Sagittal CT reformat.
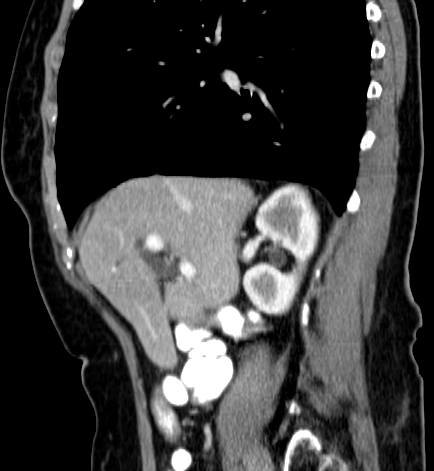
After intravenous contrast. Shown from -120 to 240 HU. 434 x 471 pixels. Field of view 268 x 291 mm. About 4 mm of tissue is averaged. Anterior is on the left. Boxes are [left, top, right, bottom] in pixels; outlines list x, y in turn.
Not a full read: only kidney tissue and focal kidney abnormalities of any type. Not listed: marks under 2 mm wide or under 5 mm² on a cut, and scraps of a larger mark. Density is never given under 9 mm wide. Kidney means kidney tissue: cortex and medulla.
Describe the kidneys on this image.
Right kidney tissue: in two parts, outline [259, 265, 271, 265, 275, 267, 282, 275, 286, 276, 289, 274, 295, 274, 298, 278, 297, 289, 292, 302, 289, 307, 280, 314, 266, 314, 257, 309, 249, 299, 244, 289, 243, 281, 245, 274, 249, 272, 252, 268] and outline [288, 185, 294, 185, 303, 191, 309, 200, 309, 203, 317, 218, 317, 243, 311, 257, 306, 263, 298, 263, 298, 261, 284, 246, 283, 242, 280, 239, 271, 239, 263, 236, 259, 232, 256, 225, 260, 208, 277, 190].
No focal abnormality is marked in the right kidney on this image.